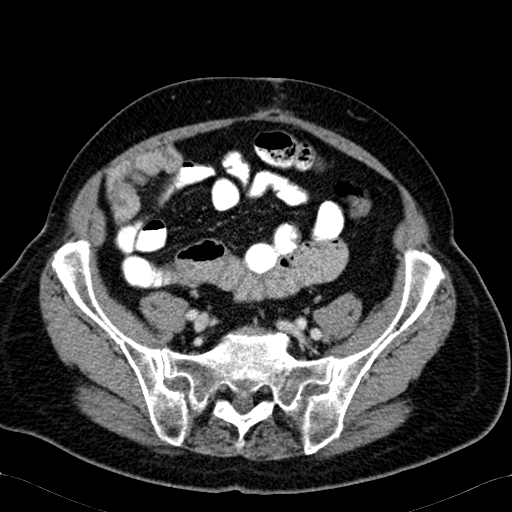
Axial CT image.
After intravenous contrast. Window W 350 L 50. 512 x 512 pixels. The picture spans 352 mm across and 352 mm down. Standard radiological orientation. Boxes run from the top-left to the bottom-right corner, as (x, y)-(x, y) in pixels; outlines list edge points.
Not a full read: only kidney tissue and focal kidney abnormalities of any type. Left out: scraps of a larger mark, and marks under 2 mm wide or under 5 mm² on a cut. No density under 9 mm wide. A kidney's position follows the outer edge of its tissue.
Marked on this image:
No kidney is on this slice, which lies roughly 7 cm below the level of the kidney.